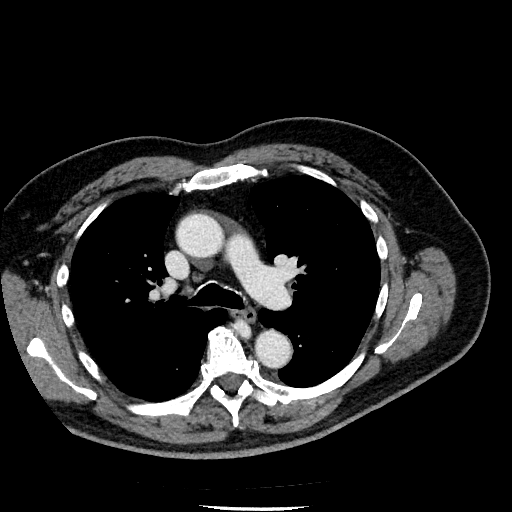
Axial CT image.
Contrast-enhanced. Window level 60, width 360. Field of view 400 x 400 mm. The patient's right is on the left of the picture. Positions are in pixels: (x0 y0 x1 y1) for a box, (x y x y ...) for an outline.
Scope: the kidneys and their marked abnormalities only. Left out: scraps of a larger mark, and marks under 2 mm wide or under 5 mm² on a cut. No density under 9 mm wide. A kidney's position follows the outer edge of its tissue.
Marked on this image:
The slice lies above the level of the kidney, by roughly 14 cm; no kidney tissue is cut.